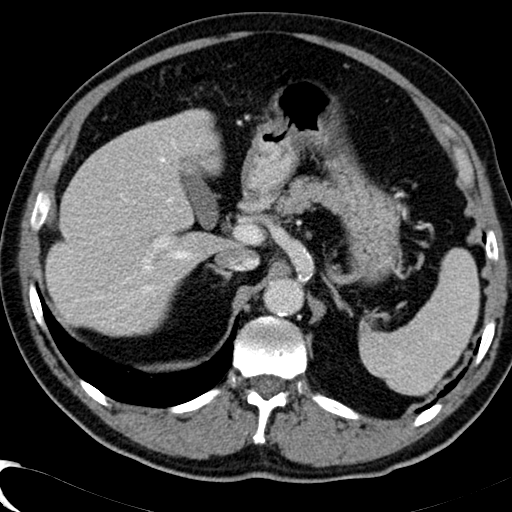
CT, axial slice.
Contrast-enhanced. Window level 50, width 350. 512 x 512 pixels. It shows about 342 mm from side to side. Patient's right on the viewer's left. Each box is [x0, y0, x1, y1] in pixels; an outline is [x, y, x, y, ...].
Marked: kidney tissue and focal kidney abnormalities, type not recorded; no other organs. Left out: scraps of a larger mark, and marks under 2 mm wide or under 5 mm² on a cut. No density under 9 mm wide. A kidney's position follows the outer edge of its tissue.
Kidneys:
The slice lies above the level of the kidneys, by less than 3 cm; no kidney tissue is cut.